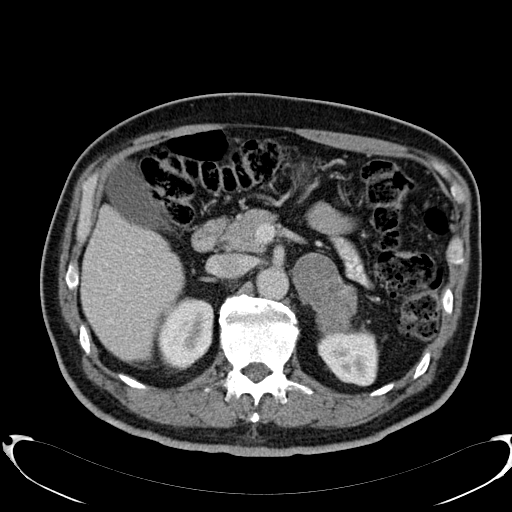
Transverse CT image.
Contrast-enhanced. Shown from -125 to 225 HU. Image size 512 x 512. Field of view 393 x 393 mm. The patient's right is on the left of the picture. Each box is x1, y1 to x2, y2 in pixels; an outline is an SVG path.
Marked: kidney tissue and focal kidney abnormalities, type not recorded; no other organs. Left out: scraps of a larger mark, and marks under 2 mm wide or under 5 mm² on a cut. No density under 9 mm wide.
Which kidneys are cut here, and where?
Right kidney x1=157 y1=298 x2=215 y2=369; the slice crosses its upper third. Left kidney x1=316 y1=330 x2=380 y2=388, cut through its upper third.
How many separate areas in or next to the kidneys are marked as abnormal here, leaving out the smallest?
None.
No focal abnormality is marked in either kidney on this image.